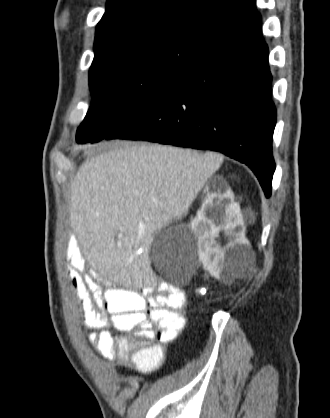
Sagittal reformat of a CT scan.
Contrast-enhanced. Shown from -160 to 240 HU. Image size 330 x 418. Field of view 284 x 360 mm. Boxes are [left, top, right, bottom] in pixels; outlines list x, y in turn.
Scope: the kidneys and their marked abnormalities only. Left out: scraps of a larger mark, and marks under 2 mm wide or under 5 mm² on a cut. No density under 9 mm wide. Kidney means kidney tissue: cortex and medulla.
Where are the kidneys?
Right kidney tissue: outline [205, 185, 208, 186, 209, 191, 216, 196, 213, 200, 212, 204, 207, 204, 205, 206, 204, 214, 217, 226, 221, 225, 221, 222, 224, 218, 223, 214, 225, 212, 225, 208, 230, 202, 231, 199, 229, 197, 225, 197, 223, 200, 220, 200, 217, 195, 222, 195, 225, 193, 227, 191, 226, 186, 231, 186, 234, 199, 241, 210, 242, 218, 244, 221, 244, 225, 238, 225, 235, 228, 234, 232, 236, 234, 238, 233, 242, 226, 245, 226, 246, 232, 244, 234, 251, 243, 250, 246, 245, 244, 234, 244, 225, 252, 224, 265, 218, 281, 213, 277, 208, 275, 206, 272, 204, 272, 203, 269, 199, 266, 199, 245, 195, 232, 188, 225, 199, 210, 201, 200, 207, 197, 207, 195, 203, 193].
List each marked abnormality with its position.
- The right kidney has a lesion of 56 mm, anterior part, outline [178, 223, 186, 223, 195, 230, 199, 244, 200, 258, 200, 263, 194, 277, 188, 284, 183, 287, 174, 287, 169, 284, 159, 272, 151, 258, 151, 242, 156, 233, 161, 230, 161, 226, 176, 225]; mean about 15 HU, close to water in density, darker than the nearby kidney tissue (about 105 HU).
- Lesion of the right kidney, 10 mm, at [195, 191, 209, 201].
- The right kidney has a lesion of 28 mm, at [203, 196, 232, 227]; average density 15 HU, hypodense to the adjacent parenchyma (105 HU).
- The right kidney has a lesion of 21 mm, at [204, 173, 230, 196]; mean about 5 HU, darker than the nearby kidney tissue (about 105 HU).
- Lesion of the right kidney, posterior part, 41 mm, at [218, 243, 257, 287]; average density 5 HU, near water density, hypodense to the adjacent parenchyma (85 HU).
- 27 mm lesion of the right kidney, posterior part, at [232, 205, 259, 236]; attenuation near 5 HU, near water density.